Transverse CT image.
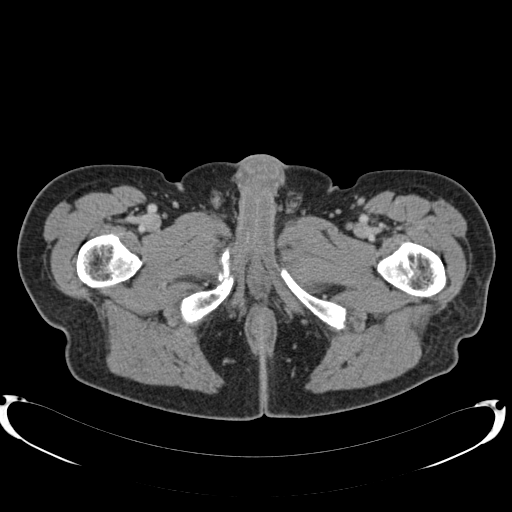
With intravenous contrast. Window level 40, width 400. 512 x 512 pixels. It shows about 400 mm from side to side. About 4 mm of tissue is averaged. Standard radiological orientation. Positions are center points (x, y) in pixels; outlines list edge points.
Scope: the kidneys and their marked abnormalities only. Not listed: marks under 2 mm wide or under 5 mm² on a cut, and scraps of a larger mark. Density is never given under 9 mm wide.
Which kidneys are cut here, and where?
The slice lies below the level of the kidneys, by roughly 23 cm; no kidney tissue is cut.
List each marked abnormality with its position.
None.